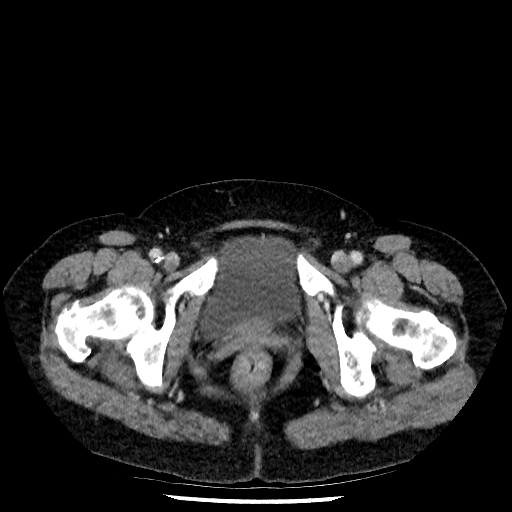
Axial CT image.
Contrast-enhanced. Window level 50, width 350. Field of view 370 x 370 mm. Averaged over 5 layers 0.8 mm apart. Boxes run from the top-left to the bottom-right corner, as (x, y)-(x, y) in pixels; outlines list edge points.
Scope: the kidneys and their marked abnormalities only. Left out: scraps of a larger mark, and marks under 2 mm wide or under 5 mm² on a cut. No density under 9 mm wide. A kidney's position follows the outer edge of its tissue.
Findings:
No kidney is on this slice, which lies roughly 16 cm below the level of the kidneys.